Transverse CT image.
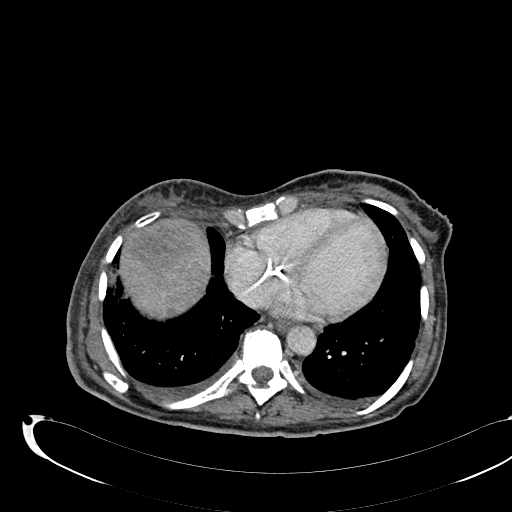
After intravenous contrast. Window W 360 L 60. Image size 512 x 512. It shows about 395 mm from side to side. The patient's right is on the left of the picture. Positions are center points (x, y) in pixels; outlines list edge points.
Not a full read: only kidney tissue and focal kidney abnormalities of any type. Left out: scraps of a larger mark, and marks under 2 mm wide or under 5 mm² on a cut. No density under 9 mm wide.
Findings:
The slice lies above the level of the kidneys, by roughly 6 cm; no kidney tissue is cut.